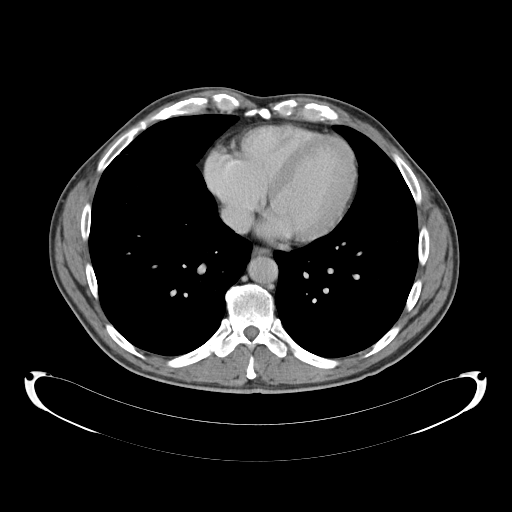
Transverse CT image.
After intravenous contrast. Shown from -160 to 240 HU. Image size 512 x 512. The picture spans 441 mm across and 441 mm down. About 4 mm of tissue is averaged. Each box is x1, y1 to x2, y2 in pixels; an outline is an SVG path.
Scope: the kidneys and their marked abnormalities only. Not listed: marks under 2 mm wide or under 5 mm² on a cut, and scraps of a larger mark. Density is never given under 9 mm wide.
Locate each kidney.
The slice lies above the level of the kidneys, by about 9 cm; no kidney tissue is cut.
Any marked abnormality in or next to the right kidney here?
No.
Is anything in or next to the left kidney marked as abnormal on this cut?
No.